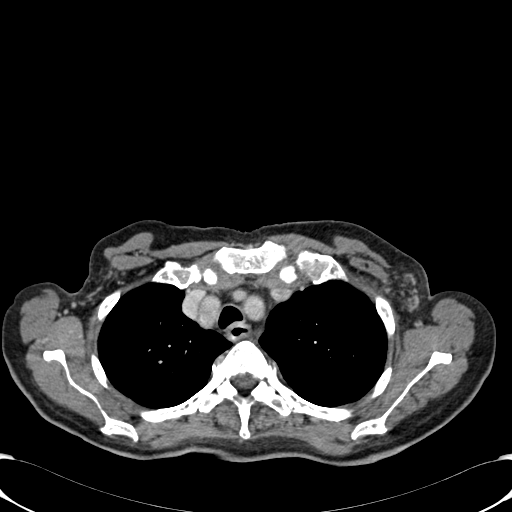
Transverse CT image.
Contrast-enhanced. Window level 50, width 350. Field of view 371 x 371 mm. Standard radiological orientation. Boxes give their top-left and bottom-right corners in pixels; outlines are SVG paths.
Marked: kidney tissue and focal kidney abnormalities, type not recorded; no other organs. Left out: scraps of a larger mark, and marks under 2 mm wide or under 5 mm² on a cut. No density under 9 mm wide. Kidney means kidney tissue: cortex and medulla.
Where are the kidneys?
This slice is about 25 cm above the level of the kidneys and shows no kidney.
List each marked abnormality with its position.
None.